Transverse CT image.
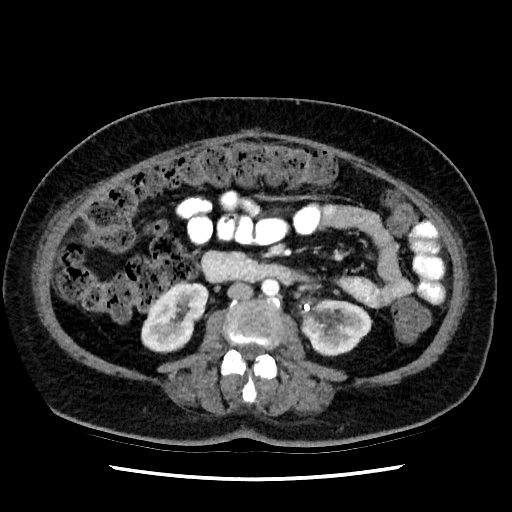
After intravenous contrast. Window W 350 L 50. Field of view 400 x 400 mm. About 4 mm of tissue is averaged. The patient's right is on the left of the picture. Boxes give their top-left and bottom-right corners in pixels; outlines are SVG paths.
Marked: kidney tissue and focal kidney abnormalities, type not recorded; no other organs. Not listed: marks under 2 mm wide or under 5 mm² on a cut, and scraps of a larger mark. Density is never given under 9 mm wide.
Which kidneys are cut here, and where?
The right renal parenchyma is at x1=140 y1=281 x2=211 y2=354. Left kidney x1=300 y1=299 x2=374 y2=358.
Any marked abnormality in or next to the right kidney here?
No. No focal abnormality is recorded in the right kidney on this cut.
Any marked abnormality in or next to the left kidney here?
No. No focal abnormality is recorded in the left kidney on this cut.